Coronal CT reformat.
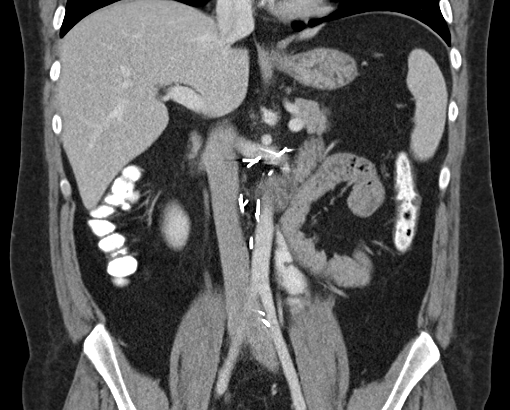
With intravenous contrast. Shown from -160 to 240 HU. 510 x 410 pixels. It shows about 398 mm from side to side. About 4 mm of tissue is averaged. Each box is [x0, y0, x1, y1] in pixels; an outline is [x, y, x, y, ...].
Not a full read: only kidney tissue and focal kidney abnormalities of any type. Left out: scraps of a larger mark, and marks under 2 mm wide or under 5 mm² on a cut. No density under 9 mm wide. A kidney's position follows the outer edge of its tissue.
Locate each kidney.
Right kidney [162, 205, 191, 249]. The left kidney is not seen on this cut.
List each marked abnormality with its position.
The right kidney shows no marked lesion here.